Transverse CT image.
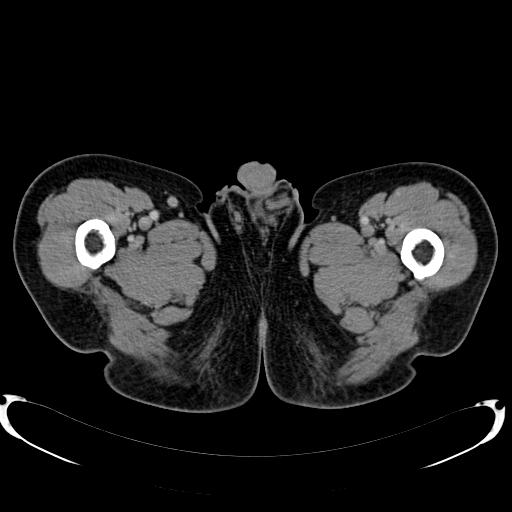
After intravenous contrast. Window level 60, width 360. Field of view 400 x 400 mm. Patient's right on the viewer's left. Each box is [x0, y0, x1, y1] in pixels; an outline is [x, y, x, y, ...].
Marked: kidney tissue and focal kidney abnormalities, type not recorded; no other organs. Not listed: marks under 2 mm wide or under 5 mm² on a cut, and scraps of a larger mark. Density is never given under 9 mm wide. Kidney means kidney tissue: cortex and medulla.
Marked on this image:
The slice lies below the level of the kidneys, by about 26 cm; no kidney tissue is cut.